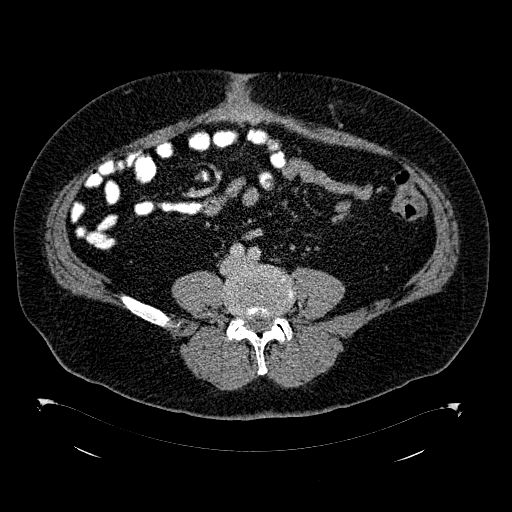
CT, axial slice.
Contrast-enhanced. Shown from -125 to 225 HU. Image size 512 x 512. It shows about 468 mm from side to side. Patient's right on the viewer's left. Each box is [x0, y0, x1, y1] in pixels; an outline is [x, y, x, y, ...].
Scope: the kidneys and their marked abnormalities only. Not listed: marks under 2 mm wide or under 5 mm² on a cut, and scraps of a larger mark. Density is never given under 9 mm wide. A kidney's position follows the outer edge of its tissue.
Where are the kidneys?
The slice lies below the level of the kidneys, by about 5 cm; no kidney tissue is cut.
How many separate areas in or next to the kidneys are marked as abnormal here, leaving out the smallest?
None.